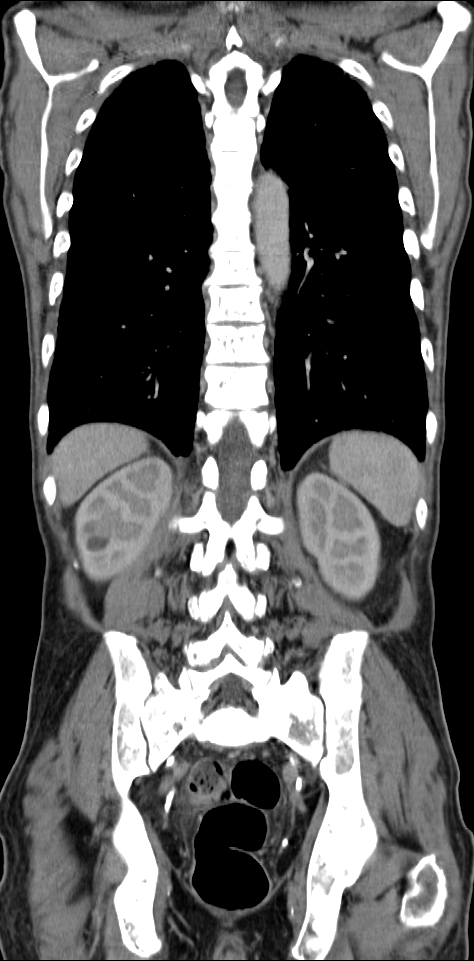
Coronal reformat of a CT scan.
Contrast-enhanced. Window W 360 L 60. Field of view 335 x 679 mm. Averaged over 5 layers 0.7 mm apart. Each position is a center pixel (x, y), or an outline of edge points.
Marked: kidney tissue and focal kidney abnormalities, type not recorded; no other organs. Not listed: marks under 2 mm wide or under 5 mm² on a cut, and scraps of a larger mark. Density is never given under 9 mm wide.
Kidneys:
Right kidney tissue: outline (146, 456) (160, 456) (169, 465) (174, 476) (167, 509) (155, 527) (149, 543) (133, 564) (116, 578) (96, 581) (88, 576) (76, 543) (77, 524) (75, 516) (79, 511) (81, 503) (95, 486) (110, 475) (117, 471) (120, 471) (124, 467) (131, 465) (137, 460) (144, 458). Left kidney tissue: outline (309, 473) (324, 473) (334, 479) (339, 484) (345, 486) (366, 506) (374, 520) (379, 533) (379, 538) (381, 540) (380, 556) (378, 560) (379, 577) (369, 592) (361, 598) (343, 598) (330, 588) (323, 581) (322, 576) (319, 573) (319, 563) (304, 549) (303, 544) (300, 540) (300, 523) (299, 515) (297, 512) (298, 487) (303, 478).
Focal abnormality of the right kidney, lateral part, 16 mm, at center (98, 543); attenuation near 15 HU, near water density.